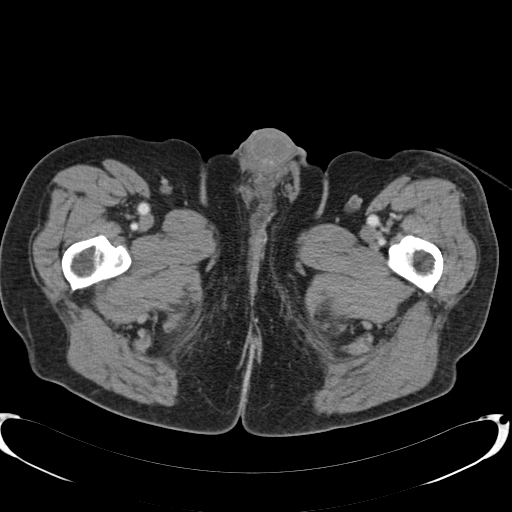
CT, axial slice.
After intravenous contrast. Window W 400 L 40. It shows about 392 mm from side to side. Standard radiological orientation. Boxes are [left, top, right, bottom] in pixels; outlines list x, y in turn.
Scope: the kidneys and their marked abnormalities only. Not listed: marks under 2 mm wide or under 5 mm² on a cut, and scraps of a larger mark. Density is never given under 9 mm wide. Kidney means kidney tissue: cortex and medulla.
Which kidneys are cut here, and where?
No kidney is on this slice, which lies roughly 22 cm below the level of the kidneys.
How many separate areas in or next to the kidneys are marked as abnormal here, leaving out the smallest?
None.